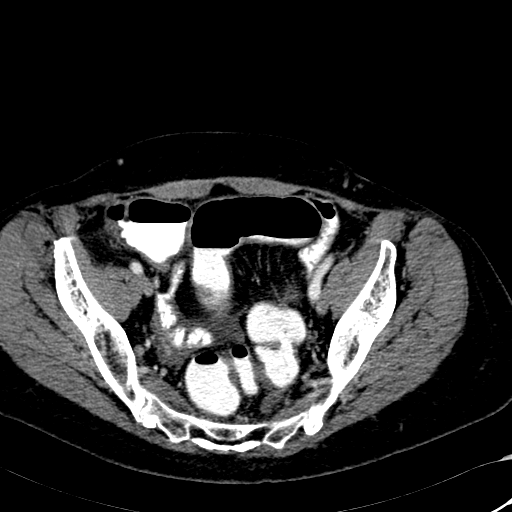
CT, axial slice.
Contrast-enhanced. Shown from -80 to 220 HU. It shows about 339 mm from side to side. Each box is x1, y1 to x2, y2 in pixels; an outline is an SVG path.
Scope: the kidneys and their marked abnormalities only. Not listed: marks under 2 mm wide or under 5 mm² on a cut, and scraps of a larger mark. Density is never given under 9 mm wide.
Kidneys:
No kidney is on this slice, which lies about 12 cm below the level of the kidney.